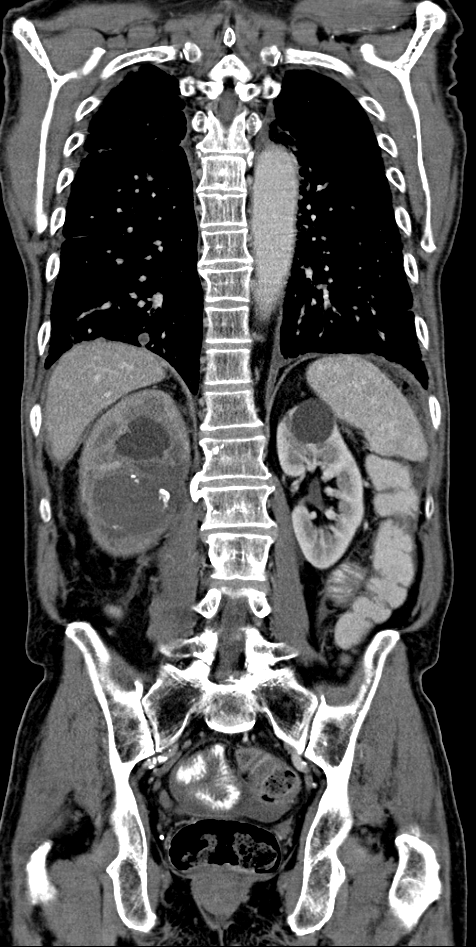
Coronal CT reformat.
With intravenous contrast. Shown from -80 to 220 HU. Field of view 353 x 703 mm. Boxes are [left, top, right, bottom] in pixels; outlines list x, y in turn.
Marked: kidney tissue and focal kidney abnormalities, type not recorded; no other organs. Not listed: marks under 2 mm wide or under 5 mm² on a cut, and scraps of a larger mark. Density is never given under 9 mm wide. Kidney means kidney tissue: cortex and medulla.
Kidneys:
Right kidney tissue: outline [143, 390, 163, 391, 173, 400, 172, 405, 188, 433, 188, 440, 191, 446, 188, 455, 184, 451, 174, 450, 168, 455, 159, 456, 162, 449, 168, 447, 171, 444, 171, 440, 151, 420, 146, 417, 140, 417, 135, 421, 127, 433, 119, 440, 117, 445, 117, 451, 120, 454, 129, 459, 123, 461, 116, 461, 112, 463, 95, 463, 93, 465, 93, 476, 96, 477, 96, 480, 87, 489, 86, 494, 90, 498, 97, 512, 96, 525, 102, 532, 111, 537, 121, 537, 131, 532, 148, 533, 165, 528, 153, 546, 139, 554, 115, 555, 113, 554, 114, 552, 112, 550, 101, 546, 96, 541, 90, 529, 87, 516, 84, 513, 85, 508, 79, 498, 79, 488, 81, 486, 81, 482, 79, 479, 81, 452, 84, 448, 87, 436, 97, 421, 116, 404, 128, 396]. Left kidney tissue: outline [296, 406, 297, 407, 291, 418, 290, 431, 293, 436, 297, 440, 305, 443, 323, 442, 331, 436, 336, 424, 363, 479, 364, 515, 362, 522, 345, 554, 334, 565, 325, 570, 319, 570, 314, 567, 305, 559, 302, 554, 296, 540, 292, 513, 297, 506, 306, 507, 316, 515, 316, 519, 313, 522, 314, 524, 326, 533, 328, 533, 335, 523, 328, 516, 335, 515, 338, 513, 338, 500, 335, 492, 337, 489, 336, 481, 333, 478, 324, 478, 322, 471, 318, 467, 313, 470, 308, 470, 302, 477, 291, 478, 284, 474, 279, 461, 277, 429, 284, 416].
Lesion of the right kidney, 86 by 73 mm, outline [173, 450, 185, 451, 187, 453, 187, 459, 189, 463, 185, 474, 186, 482, 184, 488, 186, 496, 183, 502, 184, 511, 178, 522, 170, 524, 169, 526, 162, 528, 158, 531, 149, 533, 133, 532, 126, 534, 122, 537, 110, 537, 101, 532, 96, 526, 97, 513, 90, 499, 86, 495, 88, 486, 96, 479, 96, 478, 93, 477, 93, 464, 110, 463, 114, 461, 123, 460, 147, 460, 167, 455]; mean about 35 HU, partly over 300 HU.
35 by 33 mm lesion of the left kidney, upper third, outline [309, 398, 316, 398, 325, 401, 335, 417, 335, 428, 333, 433, 331, 437, 324, 442, 306, 444, 296, 440, 290, 433, 291, 417, 294, 410, 300, 403]; about 5 HU inside, near water density.